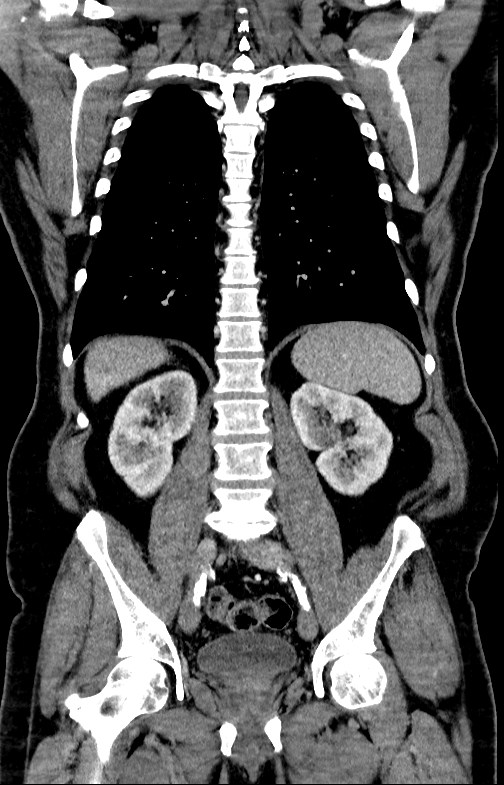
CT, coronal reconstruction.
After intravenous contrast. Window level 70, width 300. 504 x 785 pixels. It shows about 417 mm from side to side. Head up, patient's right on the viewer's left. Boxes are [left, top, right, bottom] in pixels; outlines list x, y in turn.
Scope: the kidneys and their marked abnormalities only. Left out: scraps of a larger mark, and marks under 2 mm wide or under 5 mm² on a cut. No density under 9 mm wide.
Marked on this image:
Right kidney tissue: outline [172, 370, 184, 370, 192, 376, 197, 390, 196, 415, 190, 428, 176, 442, 172, 449, 172, 464, 170, 473, 167, 478, 155, 493, 148, 496, 139, 496, 130, 487, 124, 478, 118, 473, 110, 460, 108, 453, 108, 443, 112, 431, 113, 419, 120, 406, 132, 389, 145, 381]. Left kidney tissue: outline [307, 382, 321, 384, 336, 392, 344, 392, 365, 400, 371, 406, 376, 414, 383, 420, 394, 438, 394, 446, 389, 459, 387, 470, 384, 475, 362, 495, 350, 496, 342, 494, 332, 488, 317, 468, 317, 459, 320, 454, 320, 452, 309, 450, 305, 446, 297, 430, 295, 422, 291, 415, 290, 403, 292, 396, 304, 383].
- Lesion of the left kidney, at [321, 431, 335, 448]; seen only at its margin on this cut.
No focal abnormality is marked in the right kidney on this image.